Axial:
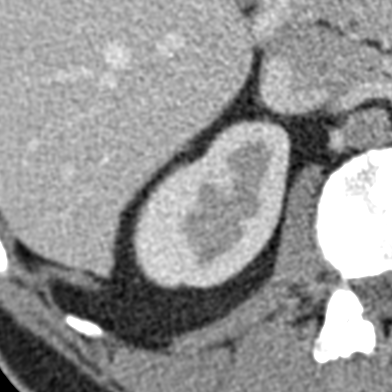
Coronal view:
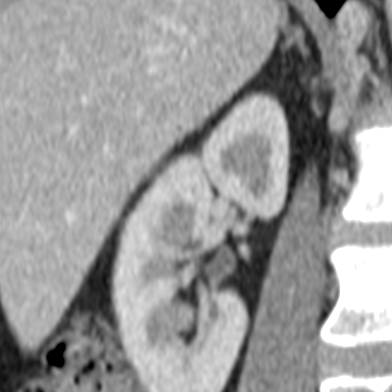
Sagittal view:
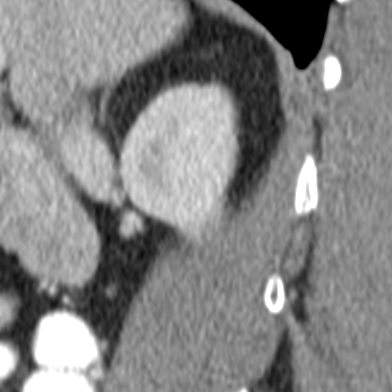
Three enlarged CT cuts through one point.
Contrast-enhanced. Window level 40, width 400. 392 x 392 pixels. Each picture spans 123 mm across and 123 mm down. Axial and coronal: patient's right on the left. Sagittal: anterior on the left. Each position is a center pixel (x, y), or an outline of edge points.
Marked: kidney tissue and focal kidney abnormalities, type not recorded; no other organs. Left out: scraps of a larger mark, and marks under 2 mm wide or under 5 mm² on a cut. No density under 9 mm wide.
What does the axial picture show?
Right kidney tissue: outline (246, 122) (273, 122) (278, 127) (285, 129) (290, 137) (290, 160) (286, 171) (286, 184) (283, 189) (283, 198) (281, 200) (281, 214) (271, 239) (264, 250) (259, 252) (259, 256) (247, 268) (218, 285) (213, 287) (159, 285) (144, 270) (137, 251) (139, 222) (147, 201) (159, 184) (167, 177) (190, 163) (203, 160) (214, 139) (231, 127) (238, 127), cut through its upper pole.
No abnormality is recorded in the right kidney on this cut.
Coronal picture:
Right kidney tissue: outline (252, 93) (266, 96) (281, 108) (286, 115) (290, 137) (290, 171) (285, 196) (278, 215) (267, 221) (255, 212) (240, 210) (232, 199) (229, 189) (211, 189) (209, 233) (201, 253) (195, 259) (180, 261) (174, 271) (176, 279) (174, 295) (177, 301) (184, 305) (195, 326) (210, 326) (213, 323) (211, 309) (213, 299) (218, 292) (230, 290) (240, 300) (246, 311) (247, 325) (240, 344) (237, 360) (221, 391) (150, 391) (128, 360) (123, 345) (120, 295) (118, 286) (113, 282) (116, 276) (114, 271) (118, 266) (118, 236) (137, 209) (148, 186) (154, 179) (183, 159) (201, 158) (207, 143) (219, 127) (235, 113) (243, 99).
No focal abnormality is marked in the right kidney on this image.
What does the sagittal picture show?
Right kidney tissue: outline (199, 83) (215, 83) (226, 89) (226, 94) (239, 117) (239, 158) (234, 172) (228, 180) (227, 197) (219, 229) (215, 234) (195, 241) (188, 239) (168, 223) (154, 220) (143, 214) (135, 205) (124, 186) (119, 160) (122, 146) (137, 117) (152, 102) (170, 87).
The right kidney shows no marked abnormality here.